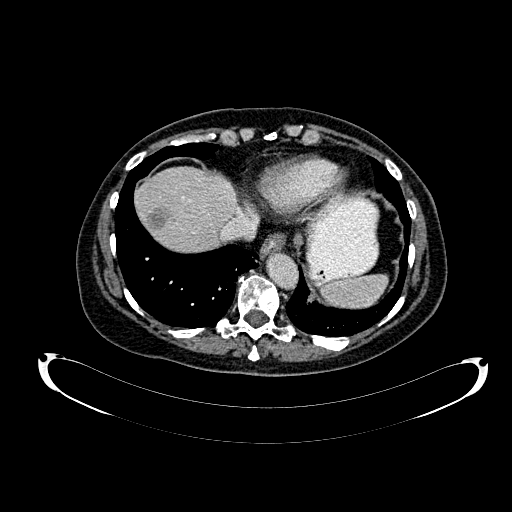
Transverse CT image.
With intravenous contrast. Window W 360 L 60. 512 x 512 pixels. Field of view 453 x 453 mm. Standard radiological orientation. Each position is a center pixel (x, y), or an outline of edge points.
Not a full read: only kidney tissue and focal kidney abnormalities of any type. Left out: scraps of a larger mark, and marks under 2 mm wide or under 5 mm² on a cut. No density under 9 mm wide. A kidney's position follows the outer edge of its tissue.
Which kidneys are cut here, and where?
This slice is about 6 cm above the level of the kidneys and shows no kidney.
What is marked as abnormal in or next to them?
None.